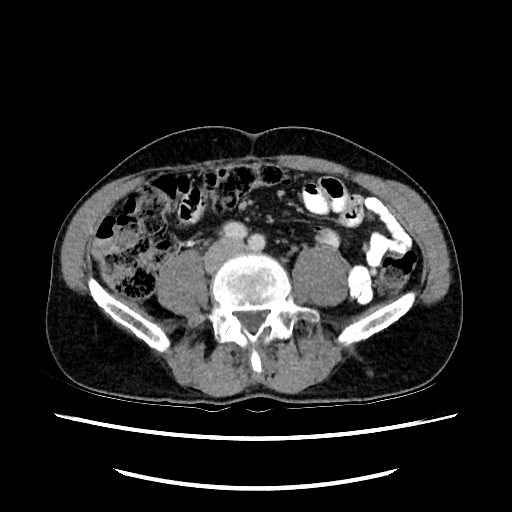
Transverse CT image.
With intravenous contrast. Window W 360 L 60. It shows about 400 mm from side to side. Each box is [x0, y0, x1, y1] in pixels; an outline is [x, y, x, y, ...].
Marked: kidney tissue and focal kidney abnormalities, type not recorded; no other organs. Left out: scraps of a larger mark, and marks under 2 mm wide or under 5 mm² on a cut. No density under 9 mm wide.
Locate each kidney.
This slice is about 4 cm below the level of the kidneys and shows no kidney.
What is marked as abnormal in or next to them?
None.